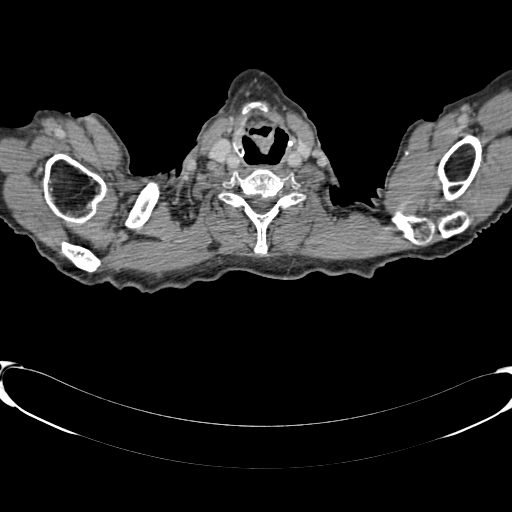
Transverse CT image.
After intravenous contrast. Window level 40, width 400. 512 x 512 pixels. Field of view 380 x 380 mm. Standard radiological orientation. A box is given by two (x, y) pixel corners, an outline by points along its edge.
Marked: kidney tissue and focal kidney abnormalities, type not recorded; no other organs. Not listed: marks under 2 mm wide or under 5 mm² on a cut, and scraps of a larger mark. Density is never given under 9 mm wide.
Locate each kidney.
This slice is roughly 25 cm above the level of the kidneys and shows no kidney.
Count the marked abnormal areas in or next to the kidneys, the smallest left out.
None.